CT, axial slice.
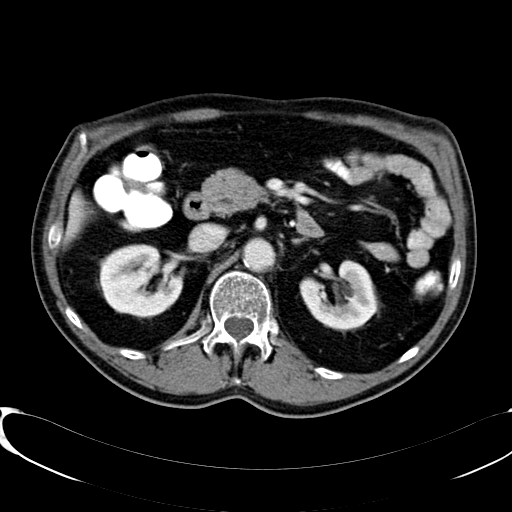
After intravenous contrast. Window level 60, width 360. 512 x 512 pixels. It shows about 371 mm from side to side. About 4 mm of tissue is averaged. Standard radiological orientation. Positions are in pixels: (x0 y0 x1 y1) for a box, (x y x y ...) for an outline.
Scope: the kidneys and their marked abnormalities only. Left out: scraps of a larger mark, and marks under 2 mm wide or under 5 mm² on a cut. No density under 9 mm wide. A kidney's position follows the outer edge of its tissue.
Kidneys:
The right renal parenchyma is at (99 244 185 318). Left kidney tissue: (299 259 379 332).
No abnormality is recorded in either kidney on this cut.